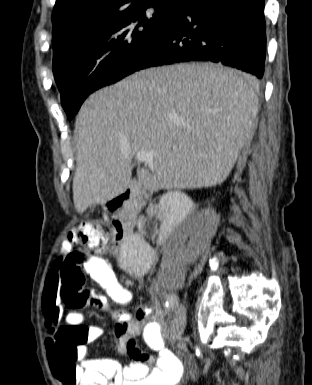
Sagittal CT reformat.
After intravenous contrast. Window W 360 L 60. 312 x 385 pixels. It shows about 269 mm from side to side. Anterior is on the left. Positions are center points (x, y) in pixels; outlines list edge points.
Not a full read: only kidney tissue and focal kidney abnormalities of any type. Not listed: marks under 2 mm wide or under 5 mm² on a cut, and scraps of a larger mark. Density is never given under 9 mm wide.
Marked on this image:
Right kidney tissue: in two parts, outline (135, 234) (144, 237) (155, 252) (158, 248) (156, 253) (157, 261) (153, 264) (150, 270) (143, 277) (135, 277) (126, 270) (124, 270) (119, 263) (119, 251) (123, 240) (129, 235) and outline (166, 192) (186, 192) (190, 195) (190, 199) (195, 204) (195, 207) (189, 216) (184, 218) (183, 221) (181, 221) (171, 230) (167, 240) (159, 244) (155, 239) (159, 237) (158, 235) (161, 222) (161, 210) (158, 204) (161, 201) (161, 197).
No lesion is recorded in the right kidney on this cut.